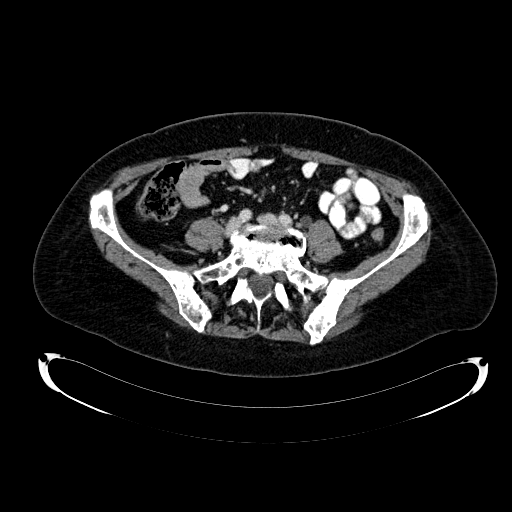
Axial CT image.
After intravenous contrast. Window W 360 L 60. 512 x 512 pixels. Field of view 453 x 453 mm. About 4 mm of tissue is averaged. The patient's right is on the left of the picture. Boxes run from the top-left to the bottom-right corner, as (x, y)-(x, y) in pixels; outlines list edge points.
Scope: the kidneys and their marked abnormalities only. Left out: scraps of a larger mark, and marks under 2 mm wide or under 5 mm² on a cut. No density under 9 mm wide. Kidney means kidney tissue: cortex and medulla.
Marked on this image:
This slice is roughly 4 cm below the level of the kidneys and shows no kidney.